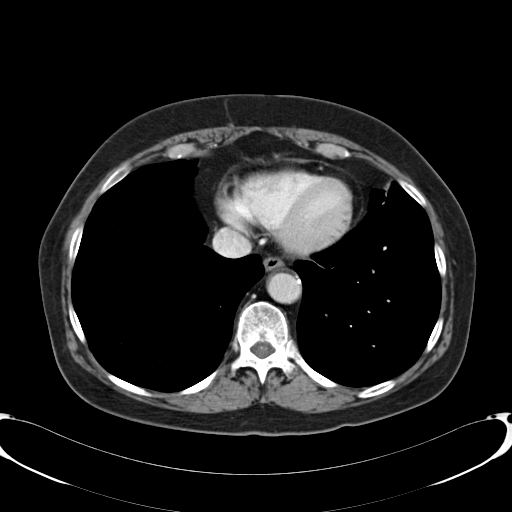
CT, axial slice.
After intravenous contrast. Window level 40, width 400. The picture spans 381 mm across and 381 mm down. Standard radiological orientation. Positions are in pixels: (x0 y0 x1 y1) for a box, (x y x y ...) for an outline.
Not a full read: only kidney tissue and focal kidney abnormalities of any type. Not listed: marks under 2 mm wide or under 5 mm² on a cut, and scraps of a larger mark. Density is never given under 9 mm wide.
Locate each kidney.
No kidney is on this slice, which lies about 4 cm above the level of the kidney.
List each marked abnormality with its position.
None.